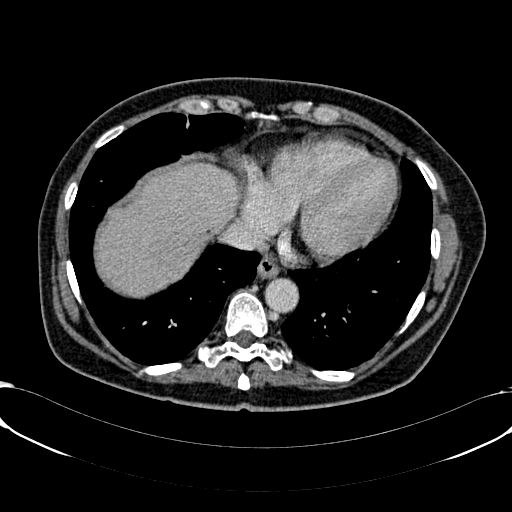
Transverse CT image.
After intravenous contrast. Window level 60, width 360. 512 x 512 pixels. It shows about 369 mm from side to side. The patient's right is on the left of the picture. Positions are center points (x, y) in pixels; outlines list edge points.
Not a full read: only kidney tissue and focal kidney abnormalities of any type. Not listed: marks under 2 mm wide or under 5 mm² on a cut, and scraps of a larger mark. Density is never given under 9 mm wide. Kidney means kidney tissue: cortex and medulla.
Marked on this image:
This slice is roughly 6 cm above the level of the kidneys and shows no kidney.